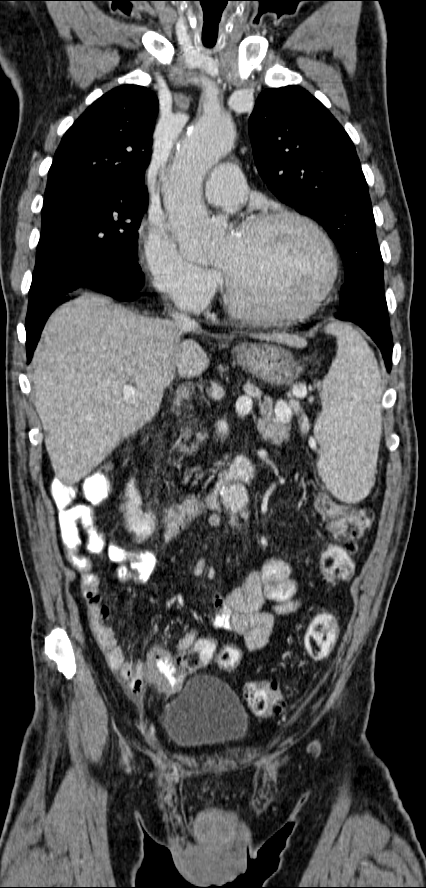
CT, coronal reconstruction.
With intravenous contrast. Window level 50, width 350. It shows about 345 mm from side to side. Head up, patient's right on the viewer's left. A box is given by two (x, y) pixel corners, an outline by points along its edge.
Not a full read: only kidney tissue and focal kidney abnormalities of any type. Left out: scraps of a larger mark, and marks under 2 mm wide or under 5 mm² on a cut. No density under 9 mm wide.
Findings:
The right renal parenchyma is at (121, 481)-(157, 540). The left kidney is not seen on this cut.
No focal lesion is recorded in the right kidney on this cut.